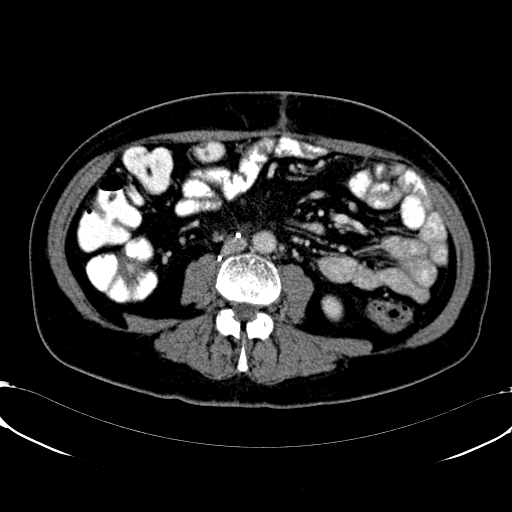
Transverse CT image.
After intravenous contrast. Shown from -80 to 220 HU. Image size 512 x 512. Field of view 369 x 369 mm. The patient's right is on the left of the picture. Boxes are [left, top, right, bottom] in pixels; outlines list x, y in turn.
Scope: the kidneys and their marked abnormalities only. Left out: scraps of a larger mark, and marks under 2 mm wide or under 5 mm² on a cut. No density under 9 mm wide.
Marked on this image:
This cut lies at the very end of the right kidney. The left renal parenchyma is at [320, 294, 345, 321], cut through its lower third.
The left kidney shows no marked abnormality here.